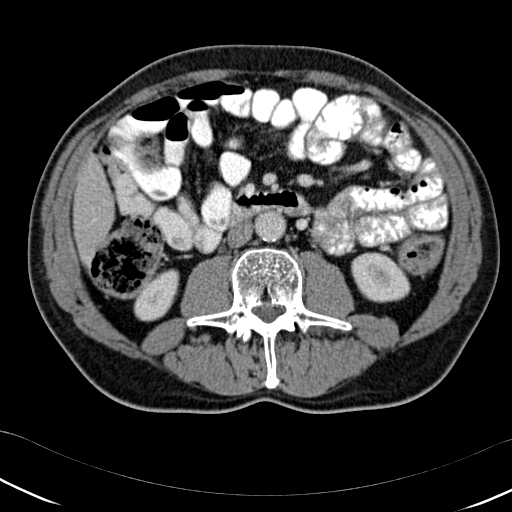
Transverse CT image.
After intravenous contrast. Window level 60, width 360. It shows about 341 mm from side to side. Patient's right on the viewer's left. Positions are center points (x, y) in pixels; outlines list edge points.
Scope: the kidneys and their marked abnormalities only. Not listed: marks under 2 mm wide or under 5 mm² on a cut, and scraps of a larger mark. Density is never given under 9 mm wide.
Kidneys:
Right kidney tissue: outline (168, 270) (176, 270) (179, 273) (179, 284) (177, 285) (176, 294) (174, 295) (174, 299) (171, 303) (170, 308) (165, 313) (165, 315) (163, 315) (158, 320) (141, 320) (138, 317) (137, 313) (135, 312) (135, 302) (137, 301) (138, 293) (140, 292) (140, 290) (143, 289) (144, 284) (147, 281) (151, 281) (152, 279) (157, 278) (161, 273) (167, 272), at the level of its lower pole. Left kidney tissue: outline (368, 252) (375, 252) (376, 254) (386, 255) (402, 270) (405, 277) (410, 282) (410, 291) (408, 292) (407, 296) (399, 300) (390, 300) (389, 302) (377, 302) (376, 300) (368, 299) (360, 291) (359, 286) (357, 285) (356, 280) (354, 279) (351, 266) (353, 265) (354, 258) (358, 257) (359, 255) (367, 254); the slice crosses its lower pole.
No focal abnormality is marked in either kidney on this image.